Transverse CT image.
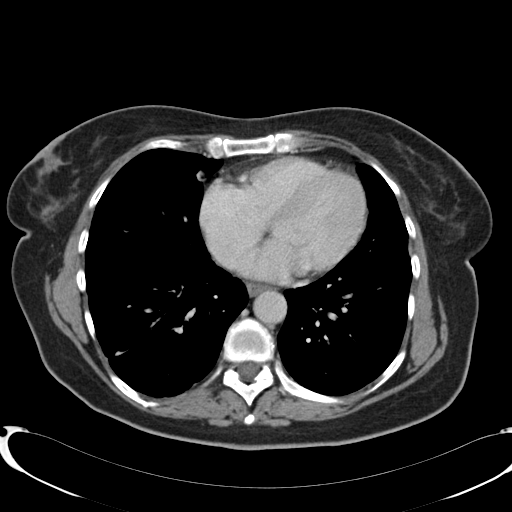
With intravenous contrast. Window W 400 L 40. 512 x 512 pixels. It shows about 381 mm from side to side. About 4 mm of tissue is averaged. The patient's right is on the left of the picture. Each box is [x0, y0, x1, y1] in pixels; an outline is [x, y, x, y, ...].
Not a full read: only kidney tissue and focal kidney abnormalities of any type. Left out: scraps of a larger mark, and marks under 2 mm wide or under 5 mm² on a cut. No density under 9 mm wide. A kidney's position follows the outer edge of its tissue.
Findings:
The slice lies above the level of the kidneys, by roughly 8 cm; no kidney tissue is cut.